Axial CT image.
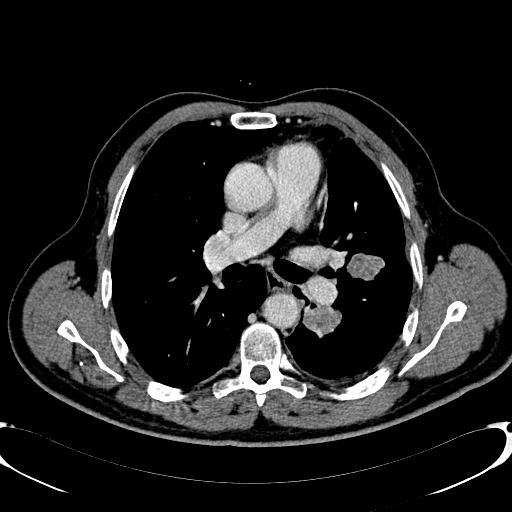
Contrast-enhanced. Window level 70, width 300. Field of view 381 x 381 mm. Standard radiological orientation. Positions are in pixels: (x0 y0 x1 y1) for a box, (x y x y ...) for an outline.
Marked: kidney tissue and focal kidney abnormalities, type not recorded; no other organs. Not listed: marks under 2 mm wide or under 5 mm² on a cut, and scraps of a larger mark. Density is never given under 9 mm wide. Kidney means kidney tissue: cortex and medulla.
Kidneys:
This slice is roughly 16 cm above the level of the kidneys and shows no kidney.